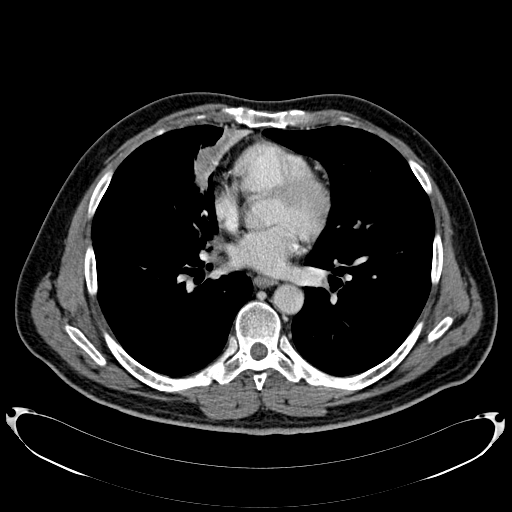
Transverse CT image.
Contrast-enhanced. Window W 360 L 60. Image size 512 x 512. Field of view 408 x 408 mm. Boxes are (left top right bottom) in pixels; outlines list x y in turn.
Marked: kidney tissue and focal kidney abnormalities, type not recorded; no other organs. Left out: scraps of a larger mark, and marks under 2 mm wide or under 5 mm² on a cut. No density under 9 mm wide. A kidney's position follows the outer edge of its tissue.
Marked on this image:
The slice lies above the level of the kidneys, by about 15 cm; no kidney tissue is cut.